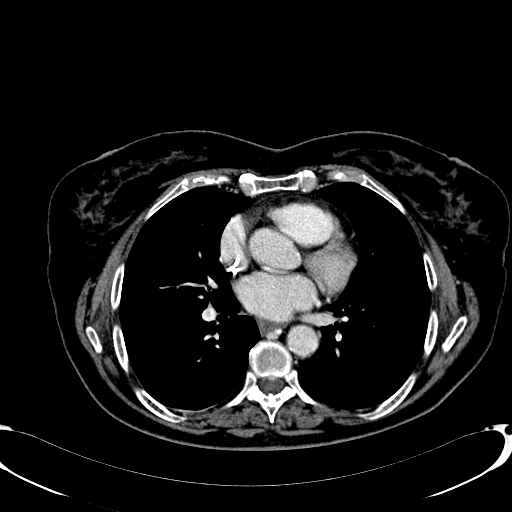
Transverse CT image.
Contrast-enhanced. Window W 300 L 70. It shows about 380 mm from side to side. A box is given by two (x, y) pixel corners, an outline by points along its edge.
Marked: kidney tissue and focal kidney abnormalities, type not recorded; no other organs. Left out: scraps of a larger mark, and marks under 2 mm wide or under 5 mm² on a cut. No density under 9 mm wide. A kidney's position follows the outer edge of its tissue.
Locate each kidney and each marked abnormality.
No kidney is on this slice, which lies roughly 12 cm above the level of the kidneys.